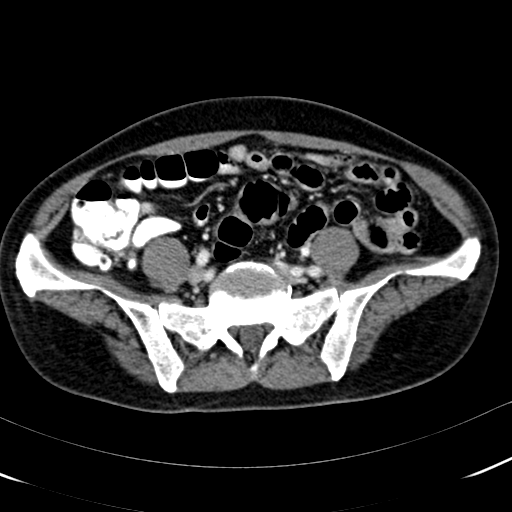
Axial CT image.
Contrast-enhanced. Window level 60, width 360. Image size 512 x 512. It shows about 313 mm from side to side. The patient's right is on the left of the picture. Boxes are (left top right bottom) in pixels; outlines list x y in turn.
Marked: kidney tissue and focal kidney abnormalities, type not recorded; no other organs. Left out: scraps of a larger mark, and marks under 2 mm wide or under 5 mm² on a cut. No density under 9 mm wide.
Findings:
This slice is roughly 7 cm below the level of the kidneys and shows no kidney.